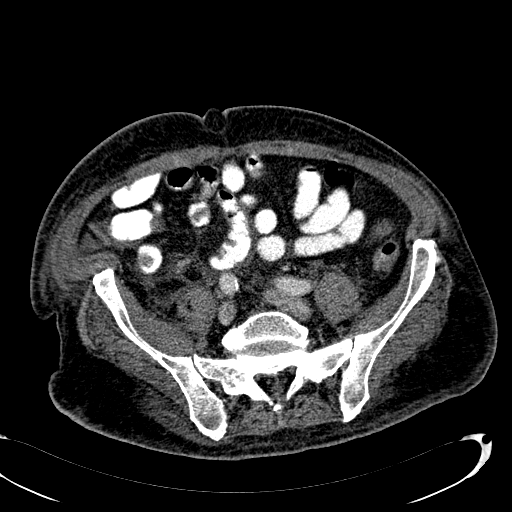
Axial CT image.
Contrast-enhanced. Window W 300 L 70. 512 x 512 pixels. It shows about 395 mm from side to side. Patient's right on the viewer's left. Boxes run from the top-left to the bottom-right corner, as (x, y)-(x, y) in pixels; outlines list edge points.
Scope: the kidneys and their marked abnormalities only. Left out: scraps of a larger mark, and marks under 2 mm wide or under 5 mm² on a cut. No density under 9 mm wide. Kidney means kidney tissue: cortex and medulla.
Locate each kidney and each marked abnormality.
This slice is less than 3 cm below the level of the kidneys and shows no kidney.